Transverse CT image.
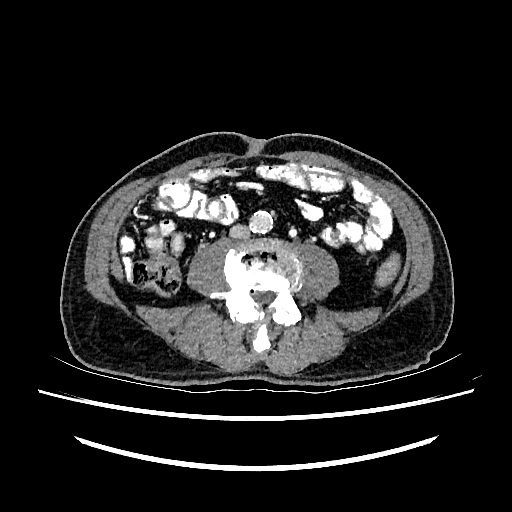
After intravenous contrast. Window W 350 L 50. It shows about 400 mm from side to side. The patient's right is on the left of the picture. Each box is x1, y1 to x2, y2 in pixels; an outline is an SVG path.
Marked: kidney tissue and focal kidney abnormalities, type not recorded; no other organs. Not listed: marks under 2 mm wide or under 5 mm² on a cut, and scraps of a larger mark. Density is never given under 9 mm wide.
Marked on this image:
No kidney is on this slice, which lies less than 3 cm below the level of the kidneys.